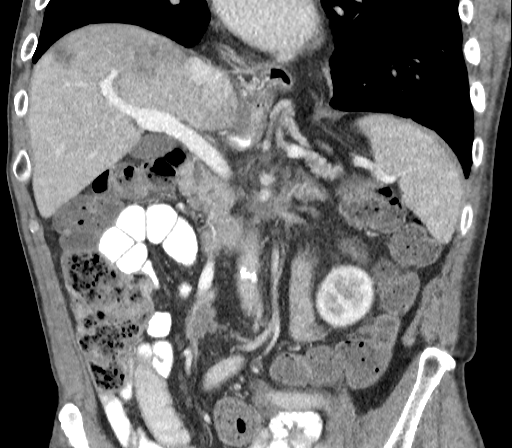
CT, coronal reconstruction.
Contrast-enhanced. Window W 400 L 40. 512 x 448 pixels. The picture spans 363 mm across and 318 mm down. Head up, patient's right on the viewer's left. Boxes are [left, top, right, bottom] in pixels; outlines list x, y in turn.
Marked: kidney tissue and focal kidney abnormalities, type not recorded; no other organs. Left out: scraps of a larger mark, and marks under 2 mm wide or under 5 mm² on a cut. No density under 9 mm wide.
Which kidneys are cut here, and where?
The right kidney is not seen on this cut. The left renal parenchyma is at [314, 264, 376, 330].
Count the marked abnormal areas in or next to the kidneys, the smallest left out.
None.
The left kidney shows no marked lesion here.